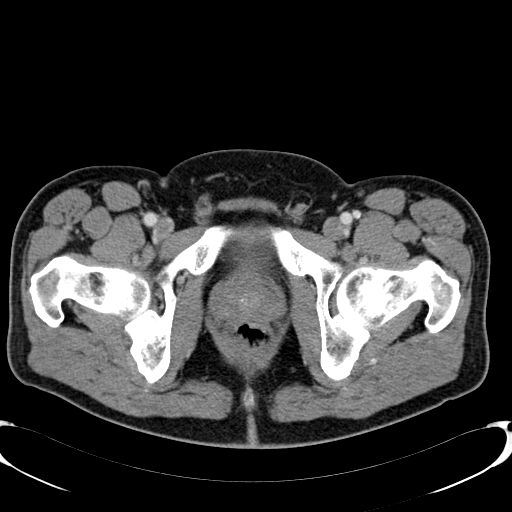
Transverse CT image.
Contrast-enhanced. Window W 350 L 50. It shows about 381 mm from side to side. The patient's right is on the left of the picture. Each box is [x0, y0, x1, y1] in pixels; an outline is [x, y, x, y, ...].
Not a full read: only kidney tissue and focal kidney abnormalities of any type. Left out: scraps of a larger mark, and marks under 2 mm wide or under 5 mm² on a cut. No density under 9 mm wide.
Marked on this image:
No kidney is on this slice, which lies roughly 22 cm below the level of the kidneys.